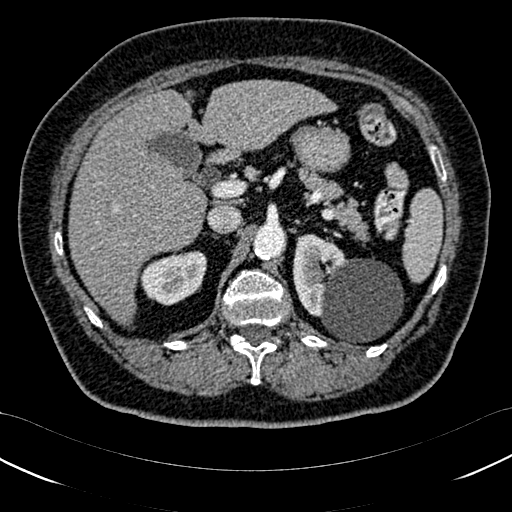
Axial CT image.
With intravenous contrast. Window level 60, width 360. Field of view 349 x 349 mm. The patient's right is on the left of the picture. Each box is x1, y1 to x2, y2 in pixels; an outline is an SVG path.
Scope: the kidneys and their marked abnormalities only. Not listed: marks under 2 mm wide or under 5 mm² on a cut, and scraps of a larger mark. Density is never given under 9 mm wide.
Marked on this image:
Right kidney tissue: x1=140 y1=250 x2=207 y2=307, at the level of its upper pole. Left kidney tissue: outline M304 235H315L323 239L324 241L332 242L342 251V253L344 254L342 256L346 259L344 263L336 267L334 265H327V263L317 264L321 265L320 267L322 273L326 277H328L327 283L324 286V289L320 297V306L322 309L321 318L311 314L302 305L298 293L296 292V287L293 279V260L296 242L301 236Z.
[{"finding": "focal abnormality", "kidney": "left", "size": "61 mm", "density": "average density 5 HU, near water density, darker than the nearby kidney tissue (about 105 HU)", "location": "outline M356 258H369L385 262L398 276L403 289L402 315L398 318L393 327L383 336L374 341L364 344L346 342L330 334L323 324L322 310L320 307V296L329 275L337 266L347 260Z"}]
No focal abnormality is recorded in the right kidney on this cut.